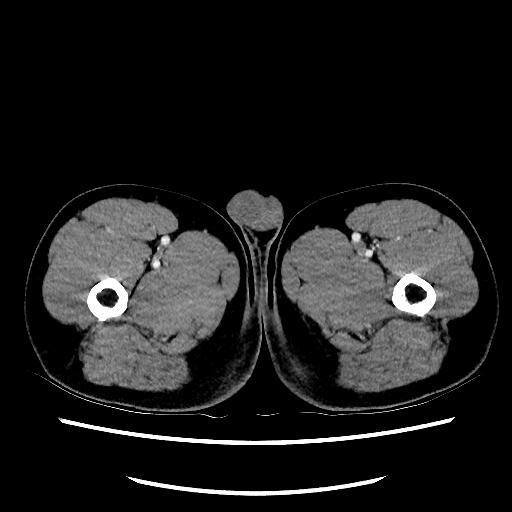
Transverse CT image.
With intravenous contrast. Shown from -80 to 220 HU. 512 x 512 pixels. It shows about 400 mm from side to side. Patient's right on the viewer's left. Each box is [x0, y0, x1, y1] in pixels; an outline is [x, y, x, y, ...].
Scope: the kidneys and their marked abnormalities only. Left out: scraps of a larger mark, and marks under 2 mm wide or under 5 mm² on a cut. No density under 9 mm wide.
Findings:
This slice is about 28 cm below the level of the kidneys and shows no kidney.